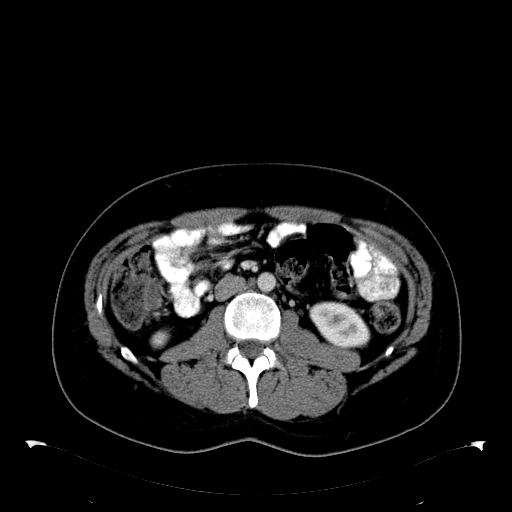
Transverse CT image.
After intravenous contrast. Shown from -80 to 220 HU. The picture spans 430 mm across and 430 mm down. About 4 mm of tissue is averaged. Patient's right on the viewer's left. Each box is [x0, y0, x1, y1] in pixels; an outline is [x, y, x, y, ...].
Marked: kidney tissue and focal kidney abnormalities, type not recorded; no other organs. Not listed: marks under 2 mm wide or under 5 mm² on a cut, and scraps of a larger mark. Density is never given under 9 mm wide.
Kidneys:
Right kidney tissue: [149, 327, 172, 350], at the level of its lower third. Left kidney tissue: [308, 300, 372, 350]; the slice crosses its lower third.
No lesion is recorded in either kidney on this cut.